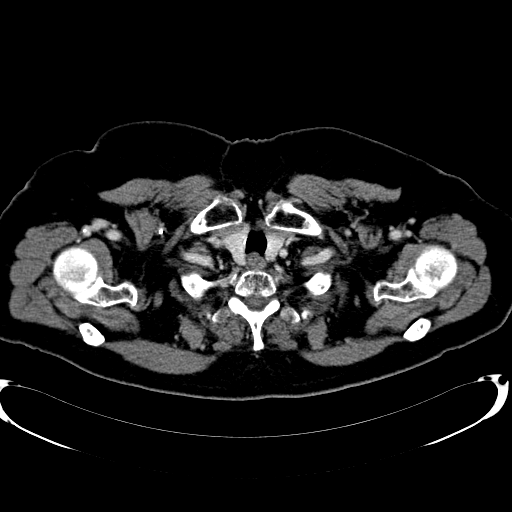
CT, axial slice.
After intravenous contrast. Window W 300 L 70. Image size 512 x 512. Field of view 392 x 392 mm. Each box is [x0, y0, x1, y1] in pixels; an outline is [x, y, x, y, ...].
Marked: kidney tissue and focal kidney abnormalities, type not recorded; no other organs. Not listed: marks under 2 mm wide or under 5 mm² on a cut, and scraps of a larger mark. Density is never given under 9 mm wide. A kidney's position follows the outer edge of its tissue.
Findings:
No kidney is on this slice, which lies about 22 cm above the level of the kidneys.